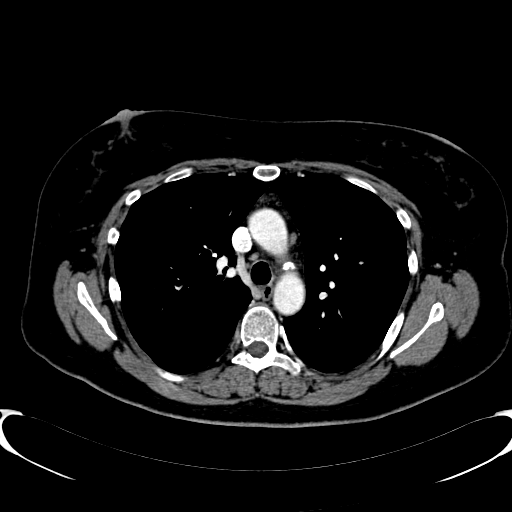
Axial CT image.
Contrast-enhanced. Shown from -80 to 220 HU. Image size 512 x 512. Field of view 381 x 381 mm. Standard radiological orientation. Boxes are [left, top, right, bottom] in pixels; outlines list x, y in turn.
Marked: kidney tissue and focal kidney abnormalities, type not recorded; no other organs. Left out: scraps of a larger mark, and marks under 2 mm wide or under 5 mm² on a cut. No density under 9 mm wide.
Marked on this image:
This slice is roughly 19 cm above the level of the kidneys and shows no kidney.